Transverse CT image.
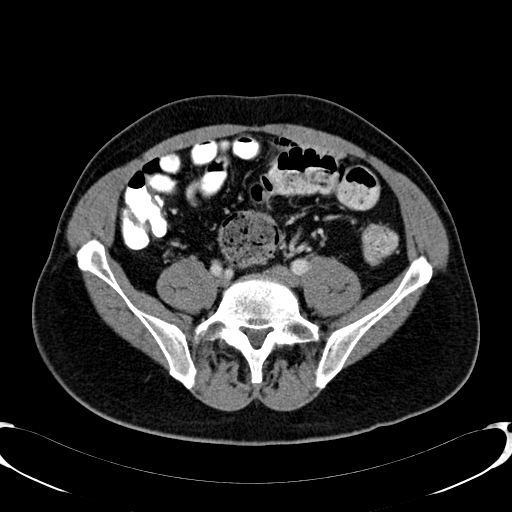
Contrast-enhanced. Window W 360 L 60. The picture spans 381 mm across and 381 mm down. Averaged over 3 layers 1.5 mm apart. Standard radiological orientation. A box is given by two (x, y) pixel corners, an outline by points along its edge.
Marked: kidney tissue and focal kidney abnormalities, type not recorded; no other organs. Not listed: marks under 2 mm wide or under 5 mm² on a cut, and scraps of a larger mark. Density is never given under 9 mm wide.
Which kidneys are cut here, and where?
No kidney is on this slice, which lies roughly 7 cm below the level of the kidneys.
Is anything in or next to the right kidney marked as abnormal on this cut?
No.
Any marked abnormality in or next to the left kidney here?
No.